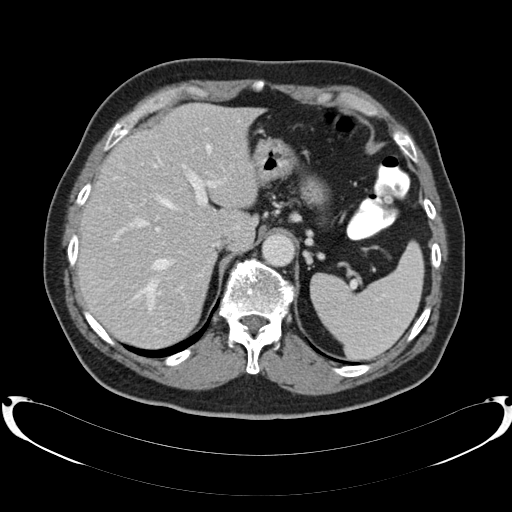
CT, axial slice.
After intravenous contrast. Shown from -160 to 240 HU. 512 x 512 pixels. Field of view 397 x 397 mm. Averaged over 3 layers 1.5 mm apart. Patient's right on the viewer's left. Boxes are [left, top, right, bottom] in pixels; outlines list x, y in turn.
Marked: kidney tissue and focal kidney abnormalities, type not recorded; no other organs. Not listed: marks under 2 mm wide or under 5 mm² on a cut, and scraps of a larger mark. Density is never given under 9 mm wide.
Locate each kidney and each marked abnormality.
No kidney is on this slice, which lies roughly 3 cm above the level of the kidneys.